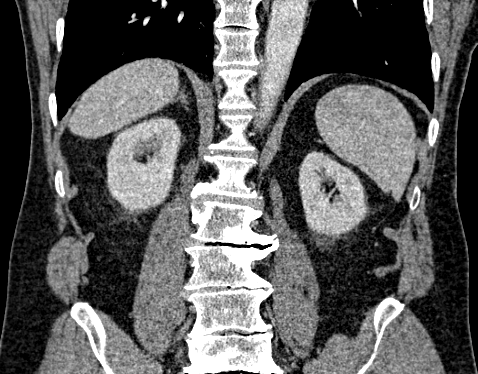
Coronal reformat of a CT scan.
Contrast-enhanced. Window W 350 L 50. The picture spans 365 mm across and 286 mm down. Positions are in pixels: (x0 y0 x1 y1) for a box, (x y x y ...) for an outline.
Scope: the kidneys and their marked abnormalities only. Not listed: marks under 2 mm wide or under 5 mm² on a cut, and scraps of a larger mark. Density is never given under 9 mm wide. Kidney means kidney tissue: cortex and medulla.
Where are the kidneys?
Right kidney (106 115 183 215). Left kidney (297 148 369 245).
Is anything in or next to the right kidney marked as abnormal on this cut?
No. The right kidney shows no marked focal abnormality here.
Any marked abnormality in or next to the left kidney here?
None to list on this cut.